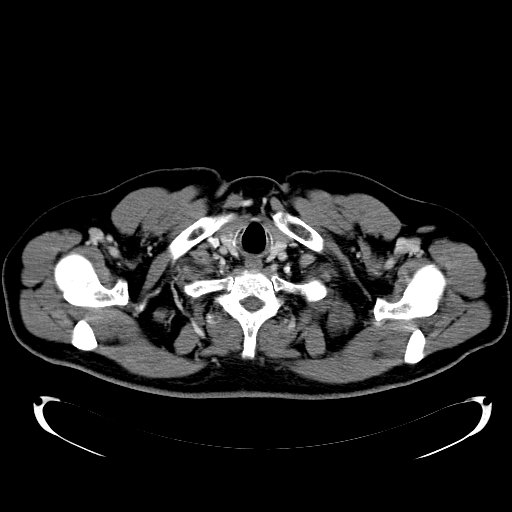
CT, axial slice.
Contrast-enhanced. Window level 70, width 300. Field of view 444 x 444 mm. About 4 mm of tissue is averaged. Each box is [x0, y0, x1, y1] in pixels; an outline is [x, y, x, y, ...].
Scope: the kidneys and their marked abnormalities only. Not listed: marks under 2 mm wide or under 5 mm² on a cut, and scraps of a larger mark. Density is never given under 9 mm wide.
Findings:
No kidney is on this slice, which lies roughly 29 cm above the level of the kidneys.